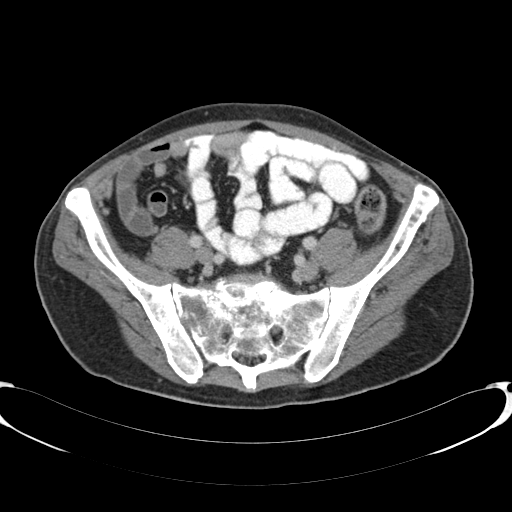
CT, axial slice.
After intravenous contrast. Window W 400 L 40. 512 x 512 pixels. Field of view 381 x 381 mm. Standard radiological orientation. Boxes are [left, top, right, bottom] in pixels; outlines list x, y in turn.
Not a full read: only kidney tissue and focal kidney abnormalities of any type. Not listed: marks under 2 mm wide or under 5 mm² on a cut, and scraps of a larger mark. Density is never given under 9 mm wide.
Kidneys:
The slice lies below the level of the kidneys, by about 10 cm; no kidney tissue is cut.